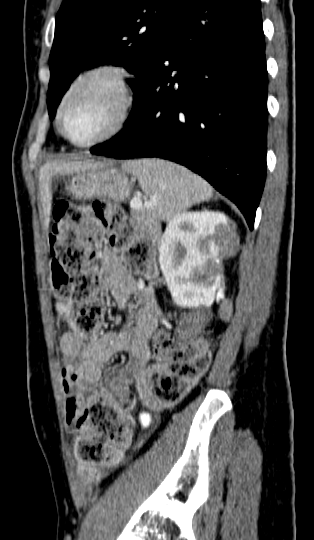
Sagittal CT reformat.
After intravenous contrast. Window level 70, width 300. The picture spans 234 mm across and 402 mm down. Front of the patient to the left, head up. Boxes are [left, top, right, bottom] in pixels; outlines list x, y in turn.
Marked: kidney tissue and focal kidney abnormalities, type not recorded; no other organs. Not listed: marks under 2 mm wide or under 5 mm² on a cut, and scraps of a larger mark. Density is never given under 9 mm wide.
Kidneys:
Left kidney tissue: outline [190, 212, 214, 212, 216, 214, 222, 214, 230, 218, 228, 224, 220, 224, 217, 226, 215, 229, 216, 232, 214, 234, 211, 234, 207, 238, 208, 241, 202, 242, 200, 244, 200, 250, 202, 252, 218, 250, 218, 258, 221, 261, 220, 265, 222, 269, 219, 271, 217, 268, 215, 268, 214, 264, 208, 264, 205, 267, 205, 268, 212, 274, 220, 273, 221, 280, 220, 286, 216, 292, 212, 304, 203, 309, 184, 307, 175, 302, 171, 296, 170, 289, 166, 282, 167, 280, 162, 270, 160, 260, 161, 242, 167, 229, 166, 224, 168, 224, 173, 218, 176, 218, 183, 214, 188, 214].
| Finding and side | Description | Size on this cut | Attenuation | Position |
|---|---|---|---|---|
| focal lesion, left kidney | - | 4.7 x 2.3 cm | average density 55 HU, darker than the nearby kidney tissue (about 155 HU) | outline [221, 299, 229, 301, 231, 303, 230, 305, 232, 307, 230, 310, 232, 313, 230, 320, 227, 321, 223, 320, 219, 316, 211, 316, 207, 319, 213, 324, 207, 325, 202, 329, 205, 332, 198, 335, 192, 341, 183, 341, 177, 338, 177, 333, 179, 330, 175, 328, 178, 323, 178, 322, 175, 320, 178, 315, 183, 314, 189, 310, 211, 312, 201, 312, 199, 313, 218, 315, 220, 313] |
| focal lesion, left kidney | posterior part | 5.0 x 3.1 cm | mean about 70 HU, lower than the kidney tissue beside it (about 145 HU) | outline [229, 220, 234, 220, 237, 226, 236, 230, 239, 236, 237, 242, 241, 245, 241, 249, 237, 252, 235, 258, 230, 258, 224, 261, 225, 286, 221, 286, 220, 275, 218, 273, 210, 274, 204, 268, 207, 264, 215, 264, 216, 268, 219, 270, 221, 269, 221, 262, 218, 259, 218, 252, 216, 250, 201, 252, 199, 250, 199, 244, 200, 242, 206, 242, 208, 240, 207, 236, 215, 232, 216, 226, 219, 224, 227, 224] |